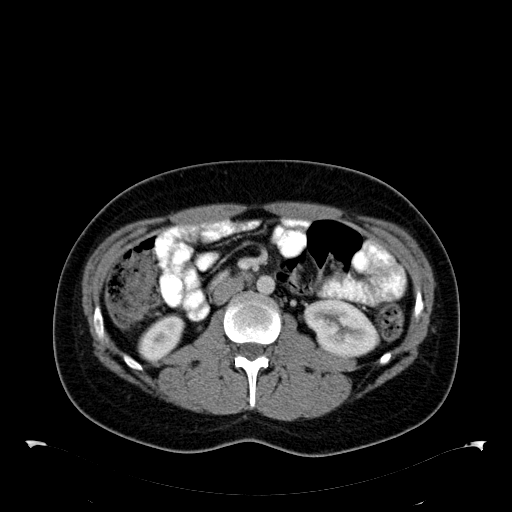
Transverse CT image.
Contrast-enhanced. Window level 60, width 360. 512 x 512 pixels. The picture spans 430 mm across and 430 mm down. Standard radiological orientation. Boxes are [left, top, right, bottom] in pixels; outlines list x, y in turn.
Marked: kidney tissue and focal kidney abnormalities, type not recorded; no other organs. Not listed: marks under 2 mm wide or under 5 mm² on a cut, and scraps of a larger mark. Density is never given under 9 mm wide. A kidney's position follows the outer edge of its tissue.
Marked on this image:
The right renal parenchyma is at [137, 314, 187, 365], cut through its lower pole. Left kidney tissue: [302, 297, 382, 359].
No focal abnormality is recorded in either kidney on this cut.